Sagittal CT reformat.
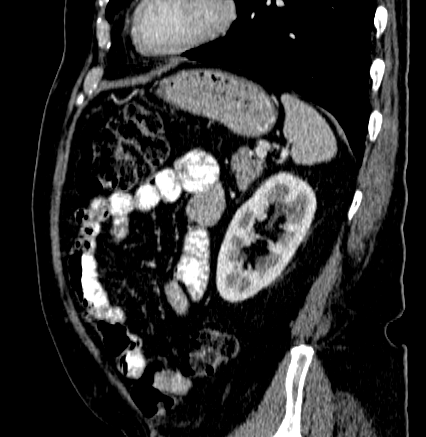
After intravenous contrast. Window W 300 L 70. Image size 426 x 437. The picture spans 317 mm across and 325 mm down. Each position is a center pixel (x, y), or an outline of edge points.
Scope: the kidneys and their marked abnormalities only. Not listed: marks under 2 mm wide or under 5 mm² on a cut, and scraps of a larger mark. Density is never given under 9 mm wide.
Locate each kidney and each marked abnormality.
Left kidney tissue: outline (281, 172) (290, 173) (308, 184) (315, 194) (317, 207) (313, 215) (311, 227) (308, 231) (308, 234) (295, 251) (291, 260) (289, 261) (283, 274) (279, 278) (252, 298) (241, 300) (239, 302) (227, 302) (219, 294) (217, 286) (217, 268) (219, 250) (225, 238) (226, 232) (229, 228) (230, 222) (234, 217) (234, 214) (237, 212) (237, 210) (256, 192) (262, 184) (274, 175) (278, 175).
No abnormality is recorded in the left kidney on this cut.